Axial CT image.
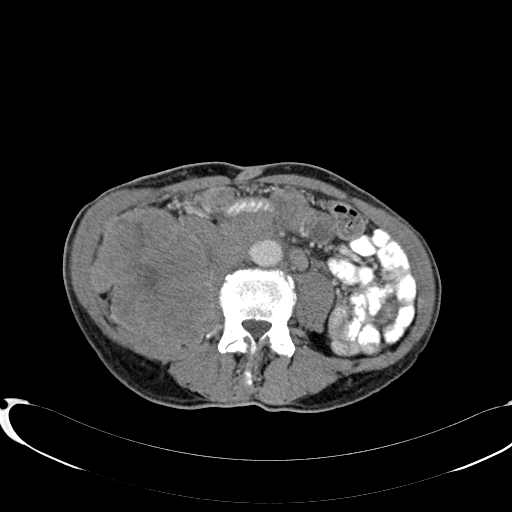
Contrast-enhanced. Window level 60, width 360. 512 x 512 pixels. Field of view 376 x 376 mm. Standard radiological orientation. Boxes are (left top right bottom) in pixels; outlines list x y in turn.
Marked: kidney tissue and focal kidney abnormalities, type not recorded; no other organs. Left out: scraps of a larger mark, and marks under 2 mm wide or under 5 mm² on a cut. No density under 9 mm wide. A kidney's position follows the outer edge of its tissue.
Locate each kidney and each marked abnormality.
The slice lies below the level of the kidneys, by less than 3 cm; no kidney tissue is cut.